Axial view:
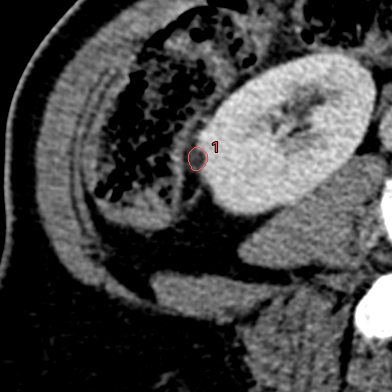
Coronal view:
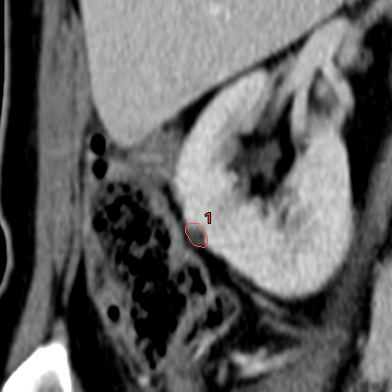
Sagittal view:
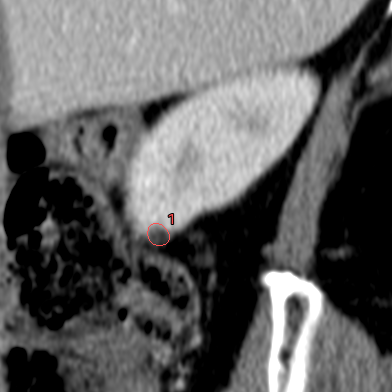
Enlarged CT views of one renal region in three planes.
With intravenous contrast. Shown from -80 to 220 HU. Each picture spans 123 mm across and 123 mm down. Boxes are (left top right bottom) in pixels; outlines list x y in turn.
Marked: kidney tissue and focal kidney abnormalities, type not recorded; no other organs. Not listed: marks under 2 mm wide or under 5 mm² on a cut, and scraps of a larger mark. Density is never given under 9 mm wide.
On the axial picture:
The right renal parenchyma is at (195 48 379 218); the slice crosses its lower pole.
1. 0.6 x 0.5 cm focal abnormality of the right kidney, lateral part.
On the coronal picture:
Right kidney (170 65 357 300).
1. 0.8 x 0.5 cm focal abnormality of the right kidney, lateral part.
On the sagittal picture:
The right renal parenchyma is at (125 65 320 238).
1. Focal abnormality of the right kidney, 0.7 x 0.6 cm.
The focal abnormality at (188 147 208 171) (axial), (185 223 208 248) (coronal) and (147 223 170 246) (sagittal) is one and the same: right kidney, lateral part, at the junction of the lower pole and mid portion, 6 x 6 x 7 mm (transverse x AP x craniocaudal).